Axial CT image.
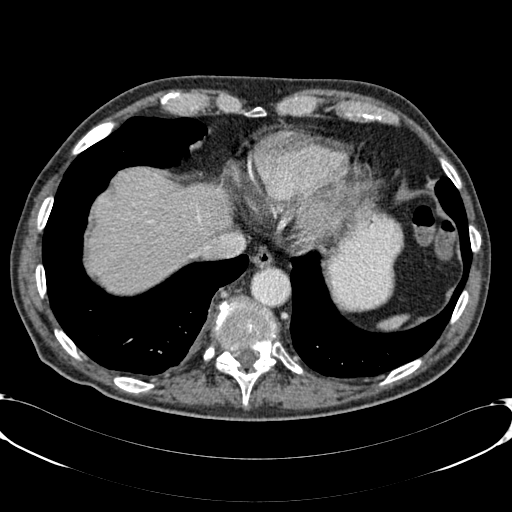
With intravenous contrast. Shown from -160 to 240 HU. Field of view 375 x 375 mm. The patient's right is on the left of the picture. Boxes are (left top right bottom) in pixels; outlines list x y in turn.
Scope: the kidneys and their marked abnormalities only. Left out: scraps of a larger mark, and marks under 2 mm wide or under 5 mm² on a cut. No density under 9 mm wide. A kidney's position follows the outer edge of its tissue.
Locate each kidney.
No kidney is on this slice, which lies about 6 cm above the level of the kidneys.
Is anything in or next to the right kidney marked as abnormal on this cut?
No.
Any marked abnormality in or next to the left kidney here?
No.